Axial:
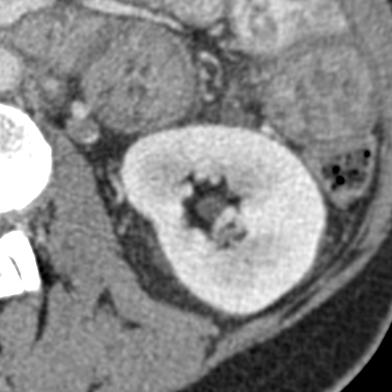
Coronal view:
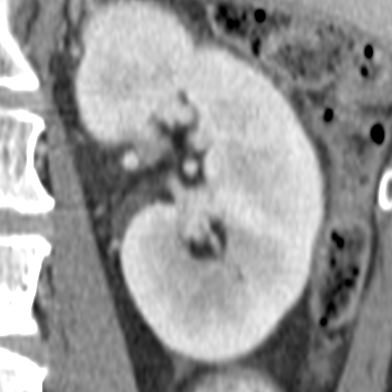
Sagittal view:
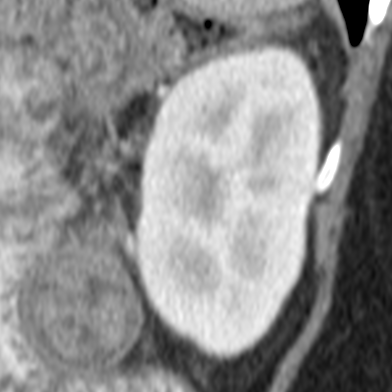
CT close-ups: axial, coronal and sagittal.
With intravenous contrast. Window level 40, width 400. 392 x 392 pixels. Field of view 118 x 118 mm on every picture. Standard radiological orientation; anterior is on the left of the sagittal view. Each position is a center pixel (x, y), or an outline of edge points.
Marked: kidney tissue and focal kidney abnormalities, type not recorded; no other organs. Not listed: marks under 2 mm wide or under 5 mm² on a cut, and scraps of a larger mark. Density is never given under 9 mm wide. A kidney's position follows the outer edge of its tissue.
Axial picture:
Left kidney tissue: outline (194, 125) (224, 125) (227, 128) (240, 128) (250, 133) (264, 136) (284, 146) (292, 154) (295, 154) (306, 168) (309, 176) (319, 189) (322, 202) (325, 205) (325, 224) (322, 227) (317, 248) (314, 251) (314, 259) (306, 272) (299, 279) (298, 283) (279, 299) (276, 299) (267, 306) (253, 309) (250, 312) (231, 312) (226, 307) (215, 304) (194, 293) (178, 277) (165, 251) (166, 247) (159, 235) (159, 227) (156, 221) (138, 209) (133, 201) (128, 198) (125, 185) (122, 181) (122, 166) (125, 163) (128, 152) (136, 141) (170, 130) (187, 130).
No abnormality is recorded in the left kidney on this cut.
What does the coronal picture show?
Left kidney tissue: outline (118, 5) (148, 5) (160, 10) (173, 18) (179, 28) (195, 42) (199, 49) (225, 50) (243, 64) (264, 75) (280, 92) (292, 115) (307, 133) (318, 163) (322, 181) (321, 218) (308, 258) (308, 269) (303, 277) (303, 292) (300, 298) (291, 303) (273, 328) (256, 345) (236, 358) (200, 359) (192, 355) (180, 354) (170, 349) (159, 338) (157, 328) (141, 310) (139, 303) (128, 289) (122, 267) (122, 246) (127, 227) (143, 211) (157, 204) (170, 204) (190, 218) (206, 220) (210, 223) (218, 237) (221, 248) (219, 251) (206, 238) (183, 242) (184, 245) (191, 250) (197, 259) (213, 258) (225, 250) (228, 244) (227, 235) (222, 228) (217, 212) (222, 208) (215, 203) (205, 173) (206, 161) (202, 146) (213, 143) (198, 138) (196, 133) (201, 113) (198, 107) (186, 96) (180, 98) (178, 103) (180, 109) (174, 110) (167, 115) (148, 116) (127, 129) (105, 137) (100, 137) (93, 132) (81, 113) (77, 103) (76, 81) (83, 62) (83, 48) (86, 36) (91, 22) (98, 15).
No abnormality is recorded in the left kidney on this cut.
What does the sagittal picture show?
Left kidney tissue: outline (273, 46) (286, 47) (289, 53) (302, 63) (311, 82) (314, 98) (319, 110) (321, 140) (318, 148) (318, 163) (315, 170) (314, 186) (309, 199) (309, 212) (305, 230) (305, 252) (298, 273) (266, 333) (239, 351) (206, 349) (168, 323) (157, 312) (155, 303) (149, 293) (148, 276) (143, 268) (143, 260) (139, 249) (141, 196) (145, 178) (146, 159) (160, 112) (180, 80) (224, 60) (237, 51) (261, 50).
The left kidney shows no marked abnormality here.